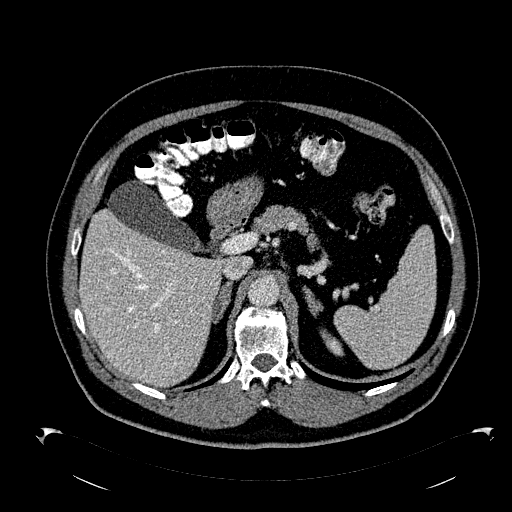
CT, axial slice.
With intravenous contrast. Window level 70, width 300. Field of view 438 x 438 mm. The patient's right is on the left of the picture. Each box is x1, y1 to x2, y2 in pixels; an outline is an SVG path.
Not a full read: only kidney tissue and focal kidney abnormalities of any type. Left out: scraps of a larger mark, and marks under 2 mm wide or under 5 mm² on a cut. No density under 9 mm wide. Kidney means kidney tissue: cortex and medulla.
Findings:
No right kidney on this image. Left kidney x1=318 y1=325 x2=347 y2=358, at the level of its upper pole.
No focal abnormality is marked in the left kidney on this image.